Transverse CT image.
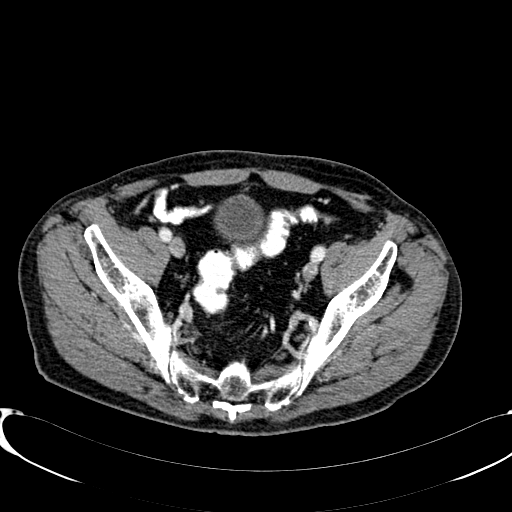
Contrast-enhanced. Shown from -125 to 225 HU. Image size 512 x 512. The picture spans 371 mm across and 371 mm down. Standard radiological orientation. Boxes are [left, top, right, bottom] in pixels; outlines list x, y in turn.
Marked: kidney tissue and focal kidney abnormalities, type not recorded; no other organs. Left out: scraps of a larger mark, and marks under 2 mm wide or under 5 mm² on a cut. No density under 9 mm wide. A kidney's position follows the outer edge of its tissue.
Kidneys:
The slice lies below the level of the kidneys, by about 13 cm; no kidney tissue is cut.